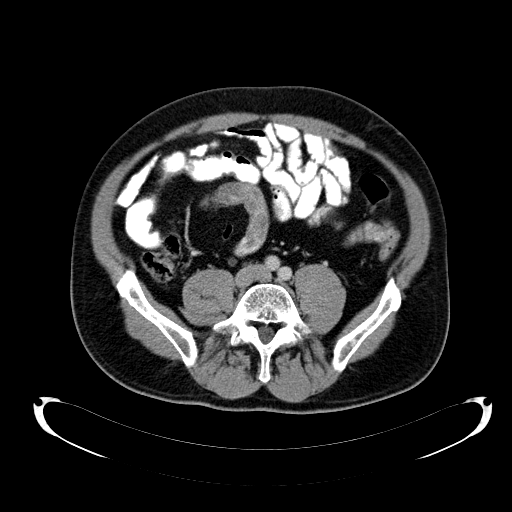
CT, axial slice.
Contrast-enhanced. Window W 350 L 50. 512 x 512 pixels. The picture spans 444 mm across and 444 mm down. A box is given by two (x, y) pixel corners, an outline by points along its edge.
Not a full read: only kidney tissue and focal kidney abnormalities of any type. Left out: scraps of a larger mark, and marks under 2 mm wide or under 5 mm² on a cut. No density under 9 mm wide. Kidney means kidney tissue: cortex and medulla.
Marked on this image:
No kidney is on this slice, which lies about 3 cm below the level of the kidneys.